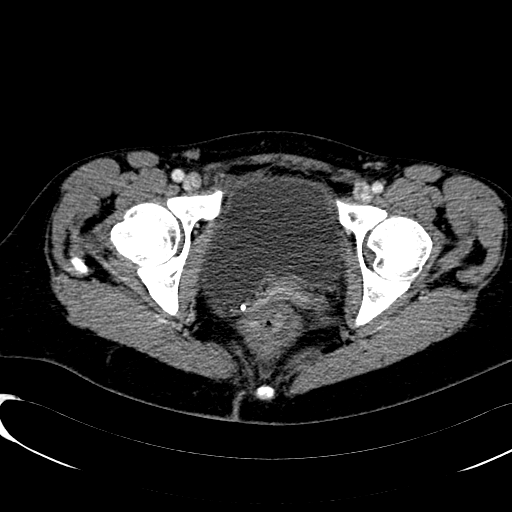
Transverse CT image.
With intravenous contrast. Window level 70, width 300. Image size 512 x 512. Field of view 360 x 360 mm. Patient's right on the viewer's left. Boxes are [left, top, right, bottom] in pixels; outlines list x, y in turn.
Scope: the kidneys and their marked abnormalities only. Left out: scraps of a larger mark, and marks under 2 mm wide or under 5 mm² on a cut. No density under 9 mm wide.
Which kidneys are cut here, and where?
This slice is roughly 16 cm below the level of the kidneys and shows no kidney.
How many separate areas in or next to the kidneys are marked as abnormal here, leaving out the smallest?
None.